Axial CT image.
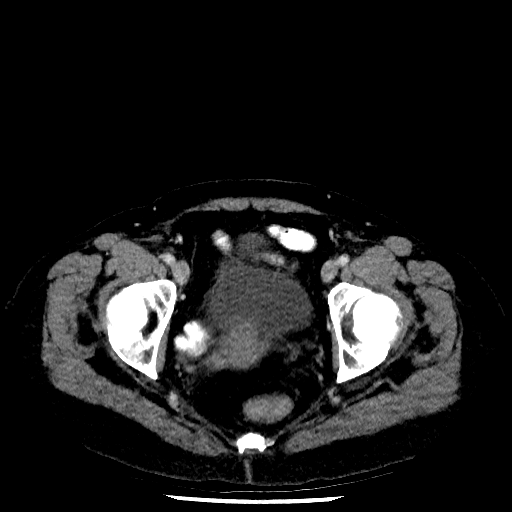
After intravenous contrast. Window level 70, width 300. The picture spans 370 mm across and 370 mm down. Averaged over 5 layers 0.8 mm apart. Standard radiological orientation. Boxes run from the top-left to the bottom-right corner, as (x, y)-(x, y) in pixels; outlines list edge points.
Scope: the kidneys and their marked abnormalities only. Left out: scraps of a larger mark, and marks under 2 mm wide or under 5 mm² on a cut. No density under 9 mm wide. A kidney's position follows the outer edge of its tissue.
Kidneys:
This slice is about 13 cm below the level of the kidneys and shows no kidney.